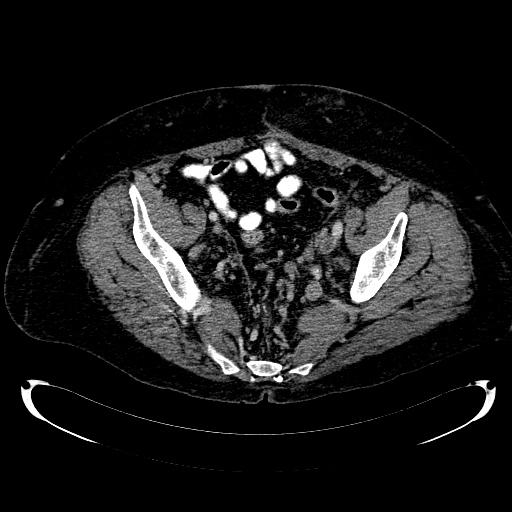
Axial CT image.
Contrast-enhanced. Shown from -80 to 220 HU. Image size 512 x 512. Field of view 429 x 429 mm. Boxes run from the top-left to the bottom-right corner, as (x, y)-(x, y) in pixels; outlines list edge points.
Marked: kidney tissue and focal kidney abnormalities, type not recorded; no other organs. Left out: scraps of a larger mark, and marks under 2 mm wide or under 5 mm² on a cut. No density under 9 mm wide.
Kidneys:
This slice is about 12 cm below the level of the kidney and shows no kidney.